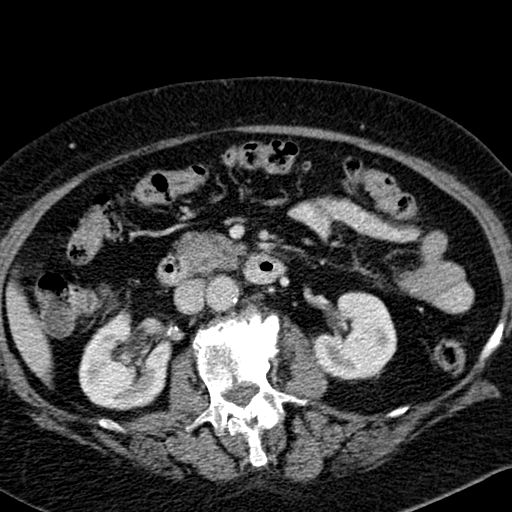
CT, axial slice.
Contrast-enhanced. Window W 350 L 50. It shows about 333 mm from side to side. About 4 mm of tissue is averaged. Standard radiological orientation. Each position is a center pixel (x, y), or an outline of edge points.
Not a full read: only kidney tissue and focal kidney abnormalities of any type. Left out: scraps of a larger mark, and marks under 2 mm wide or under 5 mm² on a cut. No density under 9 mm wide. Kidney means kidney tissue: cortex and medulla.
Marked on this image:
Right kidney tissue: outline (121, 314) (128, 314) (131, 318) (131, 331) (129, 332) (128, 338) (125, 341) (121, 341) (120, 343) (118, 343) (117, 346) (112, 350) (112, 360) (117, 361) (118, 363) (122, 362) (128, 368) (134, 369) (136, 378) (140, 376) (141, 367) (146, 362) (146, 360) (151, 356) (152, 352) (160, 344) (169, 343) (169, 345) (171, 346) (171, 357) (169, 358) (168, 366) (166, 367) (165, 381) (163, 382) (163, 387) (161, 388) (161, 391) (155, 396) (154, 400) (150, 401) (145, 406) (139, 406) (128, 409) (109, 408) (100, 406) (99, 404) (95, 404) (83, 391) (80, 381) (81, 358) (85, 353) (85, 349) (89, 341) (100, 330) (101, 327) (105, 326) (109, 321) (113, 320) (115, 317), cut through its mid portion. Left kidney tissue: outline (349, 292) (363, 292) (364, 294) (374, 295) (379, 300) (383, 301) (387, 311) (391, 315) (392, 322) (394, 323) (395, 334) (397, 335) (397, 347) (395, 348) (395, 354) (392, 356) (391, 360) (387, 362) (386, 366) (381, 370) (380, 374) (375, 375) (374, 377) (353, 378) (352, 380) (347, 380) (346, 378) (335, 377) (334, 375) (331, 375) (328, 372) (324, 371) (323, 367) (318, 361) (317, 356) (315, 355) (314, 340) (320, 335) (332, 335) (333, 337) (341, 338) (344, 341) (352, 333) (352, 321) (341, 315) (340, 309) (338, 308) (338, 298) (341, 295) (348, 294), at the level of its mid portion.
No focal abnormality is marked in either kidney on this image.